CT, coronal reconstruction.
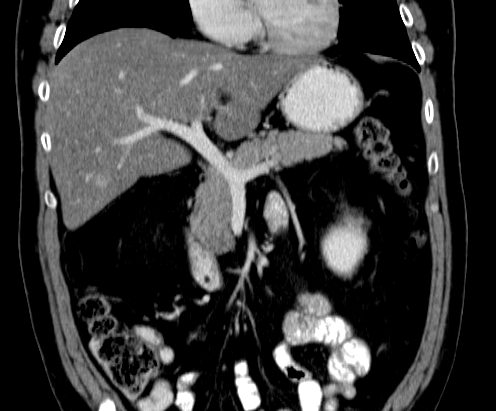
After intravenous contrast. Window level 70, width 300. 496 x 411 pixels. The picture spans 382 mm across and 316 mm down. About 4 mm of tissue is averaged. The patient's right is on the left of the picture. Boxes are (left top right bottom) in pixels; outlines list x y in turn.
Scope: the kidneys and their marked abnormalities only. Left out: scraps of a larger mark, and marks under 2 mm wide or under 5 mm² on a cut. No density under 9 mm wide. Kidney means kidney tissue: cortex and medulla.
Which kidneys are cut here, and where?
The right kidney is not seen on this cut. Left kidney tissue: (322 220 365 277).
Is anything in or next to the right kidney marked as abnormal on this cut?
No.
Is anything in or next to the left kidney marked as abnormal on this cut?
No. The left kidney shows no marked focal abnormality here.